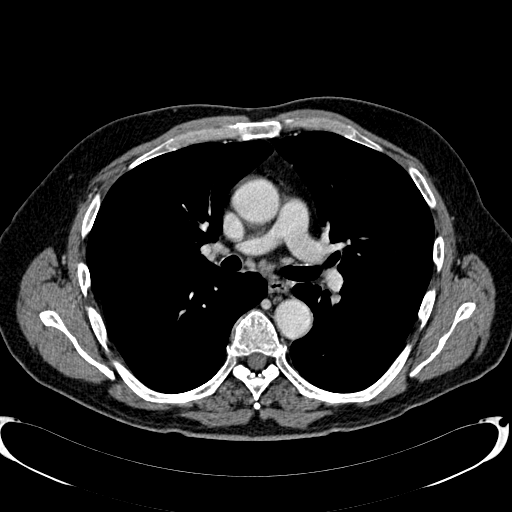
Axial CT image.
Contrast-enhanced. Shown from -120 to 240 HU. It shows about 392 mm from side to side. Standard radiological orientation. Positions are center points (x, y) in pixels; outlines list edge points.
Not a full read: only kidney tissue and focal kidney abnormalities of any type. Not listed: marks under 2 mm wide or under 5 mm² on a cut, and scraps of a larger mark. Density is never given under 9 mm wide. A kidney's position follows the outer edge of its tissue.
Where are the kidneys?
No kidney is on this slice, which lies about 16 cm above the level of the kidneys.
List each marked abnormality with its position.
None.